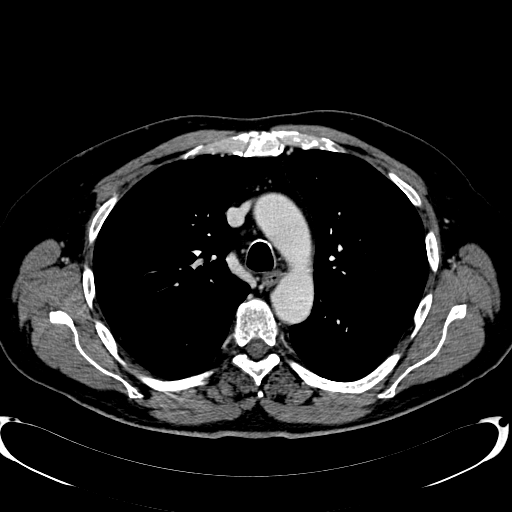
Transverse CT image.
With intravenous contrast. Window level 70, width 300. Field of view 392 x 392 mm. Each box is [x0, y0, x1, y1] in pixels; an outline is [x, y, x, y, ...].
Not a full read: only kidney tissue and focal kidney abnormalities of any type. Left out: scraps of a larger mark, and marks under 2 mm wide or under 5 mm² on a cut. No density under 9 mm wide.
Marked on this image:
This slice is roughly 19 cm above the level of the kidneys and shows no kidney.